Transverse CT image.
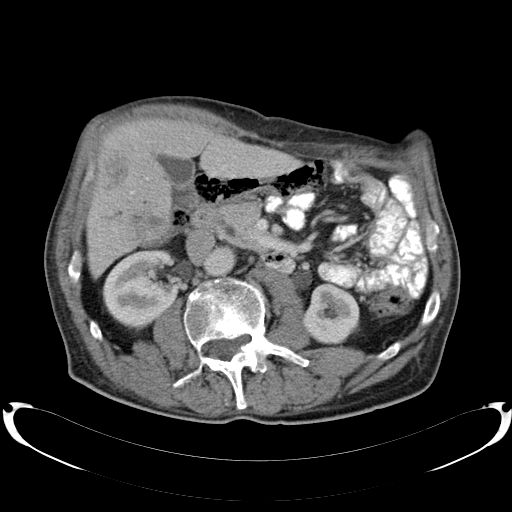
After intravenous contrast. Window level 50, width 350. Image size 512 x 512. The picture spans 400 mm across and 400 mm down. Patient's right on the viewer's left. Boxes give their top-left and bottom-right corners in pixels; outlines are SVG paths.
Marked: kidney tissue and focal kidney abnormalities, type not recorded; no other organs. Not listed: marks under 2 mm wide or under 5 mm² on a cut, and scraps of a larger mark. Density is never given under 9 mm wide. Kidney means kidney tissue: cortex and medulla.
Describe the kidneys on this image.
The right renal parenchyma is at x1=102 y1=249 x2=184 y2=330. Left kidney x1=301 y1=282 x2=362 y2=345, cut through its lower pole.
No focal lesion is recorded in either kidney on this cut.